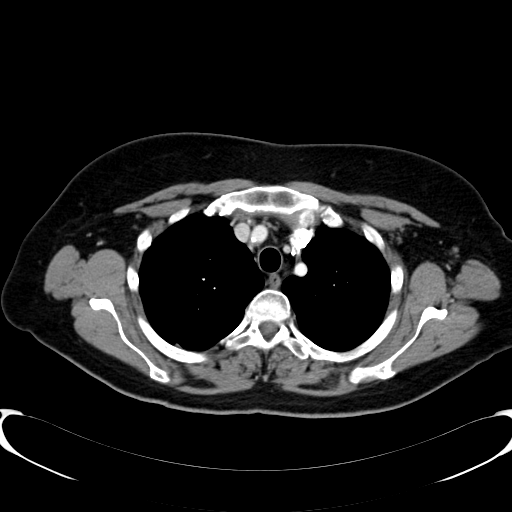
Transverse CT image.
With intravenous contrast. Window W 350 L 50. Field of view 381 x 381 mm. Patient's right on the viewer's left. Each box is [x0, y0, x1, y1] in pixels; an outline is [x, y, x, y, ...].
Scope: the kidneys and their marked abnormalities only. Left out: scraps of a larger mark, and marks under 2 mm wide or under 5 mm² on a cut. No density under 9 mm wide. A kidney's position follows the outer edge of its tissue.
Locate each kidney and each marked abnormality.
No kidney is on this slice, which lies about 24 cm above the level of the kidneys.